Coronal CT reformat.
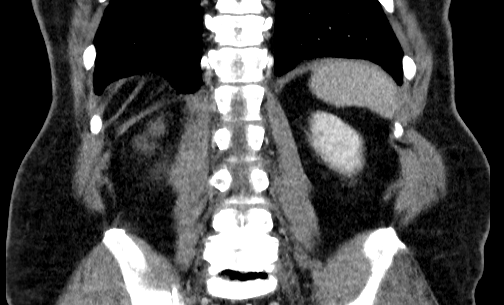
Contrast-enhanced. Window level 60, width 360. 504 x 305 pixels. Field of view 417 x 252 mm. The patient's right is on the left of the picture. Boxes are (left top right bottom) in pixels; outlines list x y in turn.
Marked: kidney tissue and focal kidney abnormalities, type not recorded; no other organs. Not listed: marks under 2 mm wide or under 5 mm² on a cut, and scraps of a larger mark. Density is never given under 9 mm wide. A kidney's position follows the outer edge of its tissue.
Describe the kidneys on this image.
No right kidney tissue is outlined on this cut, only the abnormality. Left kidney (308 110 367 179).
| Finding | Site and notes | Size | Density | Location |
|---|---|---|---|---|
| abnormality, right kidney | - | 6 by 4 mm | - | (132 138 140 148) |
No focal abnormality is marked in the left kidney on this image.